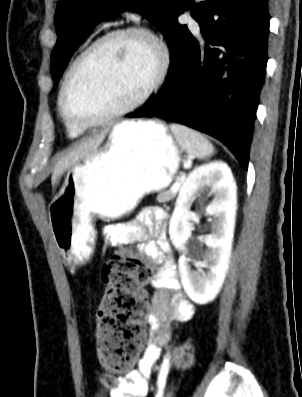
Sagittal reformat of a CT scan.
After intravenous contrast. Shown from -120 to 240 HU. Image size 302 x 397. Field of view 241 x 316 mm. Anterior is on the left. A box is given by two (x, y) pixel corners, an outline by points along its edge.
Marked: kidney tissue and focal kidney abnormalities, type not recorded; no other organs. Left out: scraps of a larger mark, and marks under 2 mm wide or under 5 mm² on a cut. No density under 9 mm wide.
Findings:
Left kidney tissue: outline (211, 161) (225, 162) (233, 173) (237, 188) (237, 213) (235, 218) (231, 257) (228, 264) (228, 269) (225, 274) (224, 284) (215, 298) (208, 303) (199, 304) (194, 302) (190, 298) (181, 283) (179, 275) (179, 258) (181, 252) (176, 249) (170, 238) (169, 223) (171, 216) (174, 212) (177, 198) (186, 179) (198, 166) (206, 164).
No abnormality is recorded in the left kidney on this cut.